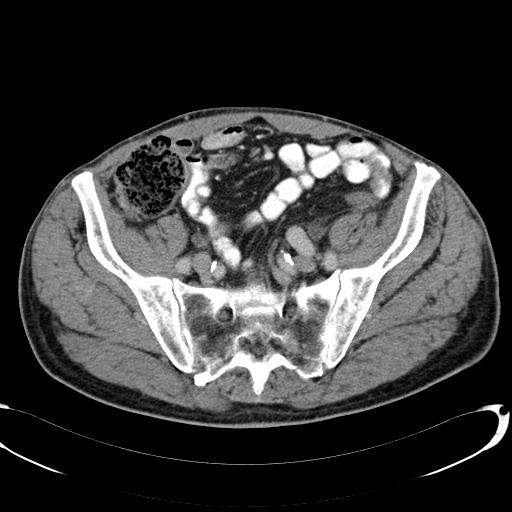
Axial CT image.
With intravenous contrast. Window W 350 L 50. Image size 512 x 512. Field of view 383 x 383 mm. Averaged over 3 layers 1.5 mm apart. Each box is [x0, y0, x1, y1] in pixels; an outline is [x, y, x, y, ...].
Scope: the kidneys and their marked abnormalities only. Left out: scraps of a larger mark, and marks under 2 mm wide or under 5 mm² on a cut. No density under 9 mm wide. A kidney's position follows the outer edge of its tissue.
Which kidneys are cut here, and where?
The slice lies below the level of the kidneys, by about 3 cm; no kidney tissue is cut.
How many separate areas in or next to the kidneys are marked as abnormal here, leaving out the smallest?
None.